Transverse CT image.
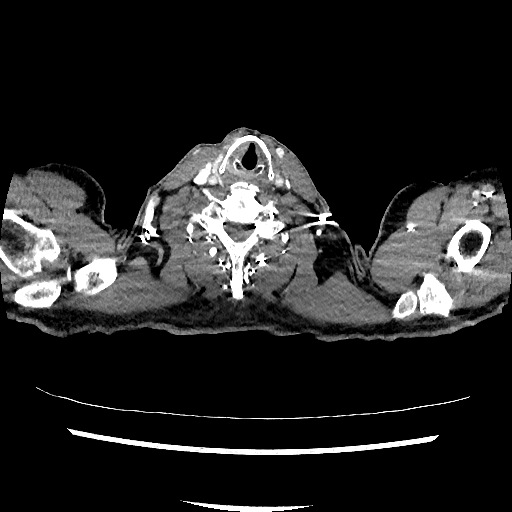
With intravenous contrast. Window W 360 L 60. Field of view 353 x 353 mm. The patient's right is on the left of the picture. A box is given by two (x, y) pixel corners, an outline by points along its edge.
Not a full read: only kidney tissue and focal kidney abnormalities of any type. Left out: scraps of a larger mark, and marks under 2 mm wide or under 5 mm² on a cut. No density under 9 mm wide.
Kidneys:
This slice is about 27 cm above the level of the kidneys and shows no kidney.